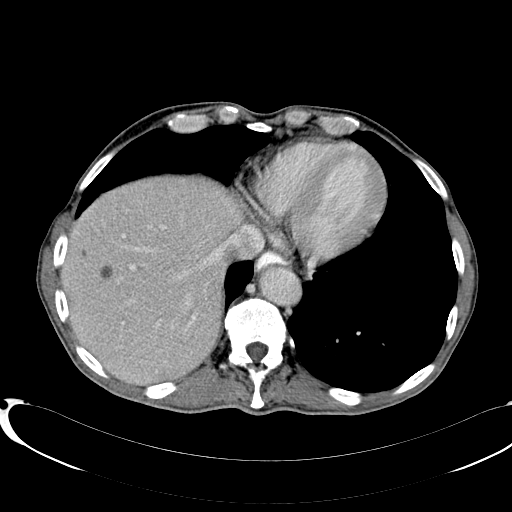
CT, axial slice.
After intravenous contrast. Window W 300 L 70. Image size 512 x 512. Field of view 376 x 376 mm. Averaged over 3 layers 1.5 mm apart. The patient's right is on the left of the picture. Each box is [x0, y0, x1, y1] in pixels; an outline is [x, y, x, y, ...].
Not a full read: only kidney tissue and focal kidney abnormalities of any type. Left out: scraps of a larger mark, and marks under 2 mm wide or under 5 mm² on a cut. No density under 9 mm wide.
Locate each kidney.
The slice lies above the level of the kidneys, by roughly 3 cm; no kidney tissue is cut.
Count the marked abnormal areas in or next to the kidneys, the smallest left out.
None.